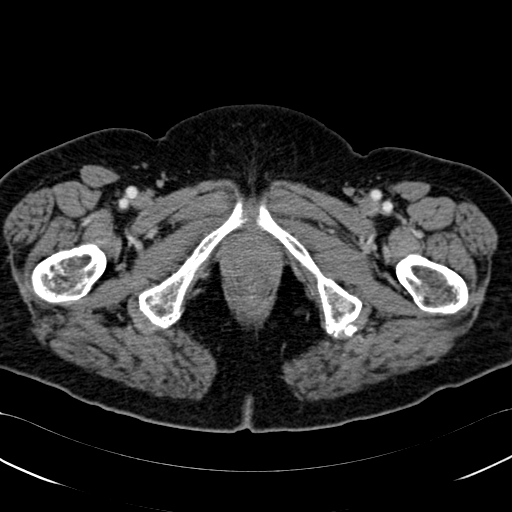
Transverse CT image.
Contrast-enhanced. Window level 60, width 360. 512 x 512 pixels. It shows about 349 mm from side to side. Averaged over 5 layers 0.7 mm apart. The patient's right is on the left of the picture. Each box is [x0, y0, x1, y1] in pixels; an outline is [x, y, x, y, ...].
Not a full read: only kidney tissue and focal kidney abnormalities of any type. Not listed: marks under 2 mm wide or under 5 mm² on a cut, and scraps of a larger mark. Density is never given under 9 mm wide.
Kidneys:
The slice lies below the level of the kidneys, by roughly 20 cm; no kidney tissue is cut.